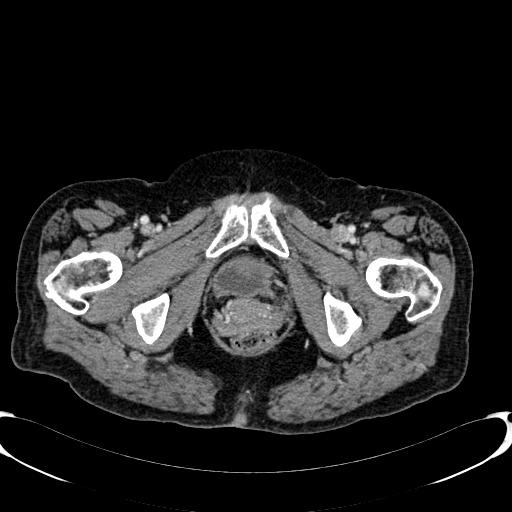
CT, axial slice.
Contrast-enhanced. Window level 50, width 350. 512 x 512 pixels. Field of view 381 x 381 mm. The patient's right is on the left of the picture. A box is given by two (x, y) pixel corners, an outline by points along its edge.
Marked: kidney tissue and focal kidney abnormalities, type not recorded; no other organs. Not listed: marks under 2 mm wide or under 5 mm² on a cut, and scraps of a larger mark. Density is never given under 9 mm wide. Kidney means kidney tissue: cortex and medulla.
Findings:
The slice lies below the level of the kidney, by roughly 16 cm; no kidney tissue is cut.